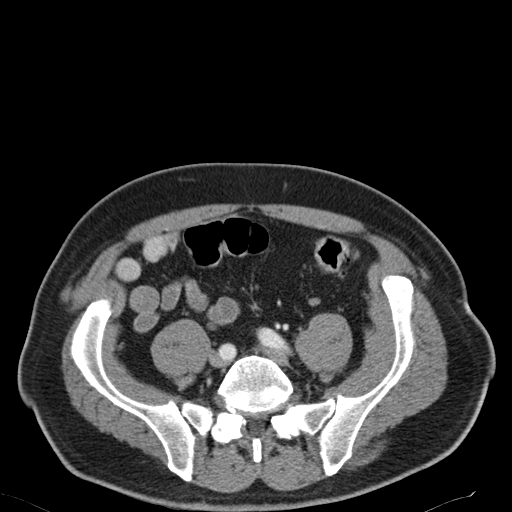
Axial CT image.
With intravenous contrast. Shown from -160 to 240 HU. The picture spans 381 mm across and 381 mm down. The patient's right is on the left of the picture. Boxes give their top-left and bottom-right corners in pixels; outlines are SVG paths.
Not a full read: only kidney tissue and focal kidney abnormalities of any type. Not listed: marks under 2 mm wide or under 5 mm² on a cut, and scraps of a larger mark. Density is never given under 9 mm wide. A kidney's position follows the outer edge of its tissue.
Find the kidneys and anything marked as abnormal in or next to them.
The slice lies below the level of the kidneys, by roughly 9 cm; no kidney tissue is cut.